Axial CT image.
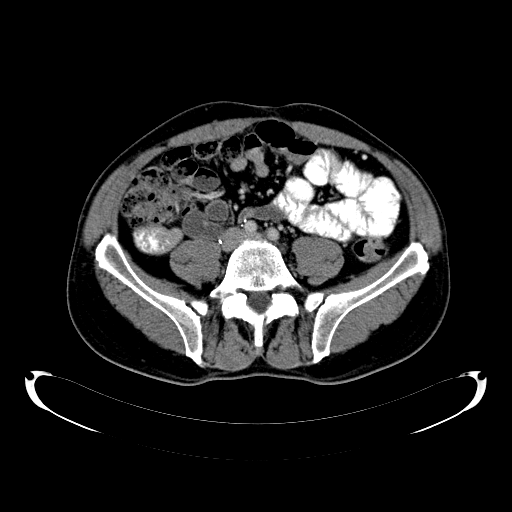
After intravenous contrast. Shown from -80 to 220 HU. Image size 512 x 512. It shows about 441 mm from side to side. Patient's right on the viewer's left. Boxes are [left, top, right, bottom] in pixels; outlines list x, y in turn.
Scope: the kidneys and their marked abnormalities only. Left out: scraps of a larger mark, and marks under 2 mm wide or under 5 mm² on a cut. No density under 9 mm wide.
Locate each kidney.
No kidney is on this slice, which lies roughly 3 cm below the level of the kidneys.
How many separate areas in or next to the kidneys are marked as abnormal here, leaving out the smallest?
None.